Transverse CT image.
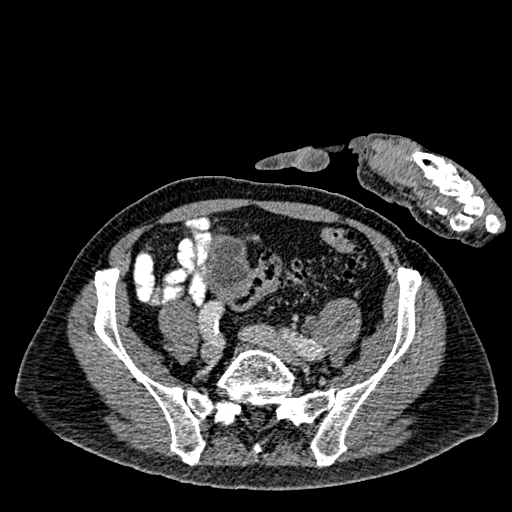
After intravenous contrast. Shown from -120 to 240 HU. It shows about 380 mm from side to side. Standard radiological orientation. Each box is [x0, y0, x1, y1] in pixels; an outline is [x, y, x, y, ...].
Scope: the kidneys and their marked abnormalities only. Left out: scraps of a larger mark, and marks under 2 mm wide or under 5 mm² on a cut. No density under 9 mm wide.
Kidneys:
No kidney is on this slice, which lies roughly 6 cm below the level of the kidney.